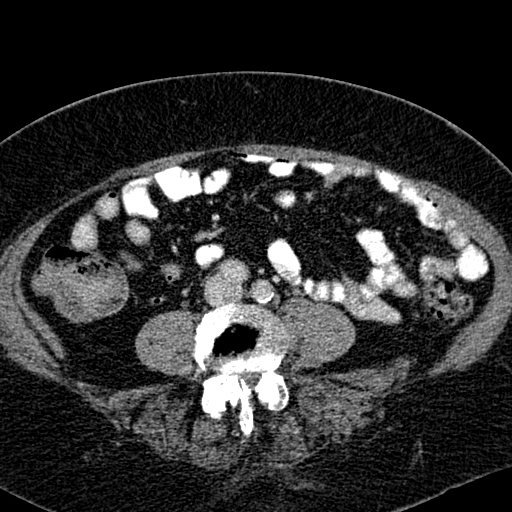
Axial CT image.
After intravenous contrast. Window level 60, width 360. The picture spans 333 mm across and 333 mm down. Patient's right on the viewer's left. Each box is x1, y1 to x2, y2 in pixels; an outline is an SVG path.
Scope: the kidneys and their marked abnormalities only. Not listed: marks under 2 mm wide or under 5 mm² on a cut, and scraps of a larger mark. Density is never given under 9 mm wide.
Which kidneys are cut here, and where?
The slice lies below the level of the kidneys, by less than 3 cm; no kidney tissue is cut.
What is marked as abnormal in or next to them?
None.